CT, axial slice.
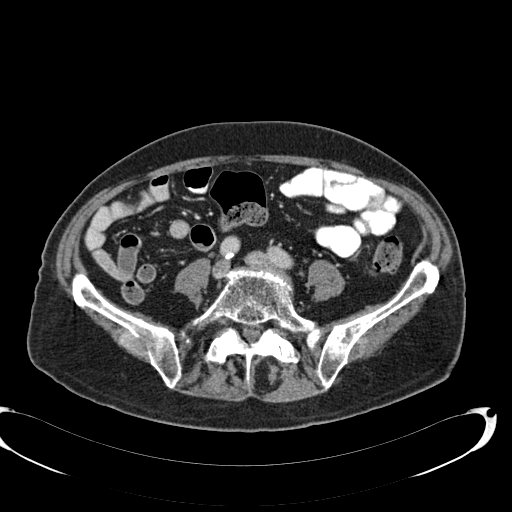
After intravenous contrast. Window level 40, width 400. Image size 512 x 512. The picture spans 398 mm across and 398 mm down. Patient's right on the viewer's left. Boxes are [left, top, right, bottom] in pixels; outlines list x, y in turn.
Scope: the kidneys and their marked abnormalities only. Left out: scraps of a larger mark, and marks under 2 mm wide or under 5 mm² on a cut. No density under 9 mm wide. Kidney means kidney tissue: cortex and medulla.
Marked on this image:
This slice is about 6 cm below the level of the kidneys and shows no kidney.